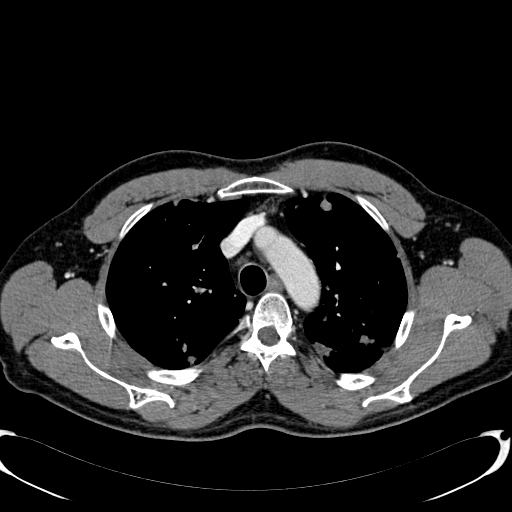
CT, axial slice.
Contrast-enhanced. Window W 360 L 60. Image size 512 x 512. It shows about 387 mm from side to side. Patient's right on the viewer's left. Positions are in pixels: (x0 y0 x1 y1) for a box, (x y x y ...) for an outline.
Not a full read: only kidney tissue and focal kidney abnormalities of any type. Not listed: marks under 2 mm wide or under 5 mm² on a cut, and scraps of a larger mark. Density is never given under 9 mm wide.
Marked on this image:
This slice is roughly 18 cm above the level of the kidney and shows no kidney.